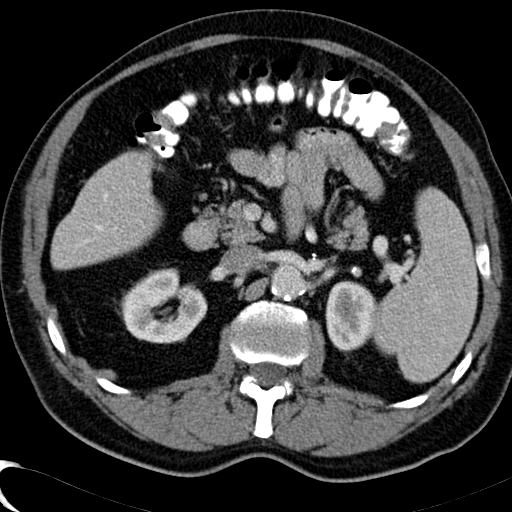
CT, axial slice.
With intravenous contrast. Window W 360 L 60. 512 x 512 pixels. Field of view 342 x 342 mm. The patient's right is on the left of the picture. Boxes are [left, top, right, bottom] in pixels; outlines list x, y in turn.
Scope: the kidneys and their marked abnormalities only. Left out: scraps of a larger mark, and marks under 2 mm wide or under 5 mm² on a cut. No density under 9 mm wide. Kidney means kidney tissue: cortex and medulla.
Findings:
The right renal parenchyma is at [121, 267, 209, 345]. The left renal parenchyma is at [324, 279, 377, 352], cut through its upper pole.
No abnormality is recorded in either kidney on this cut.